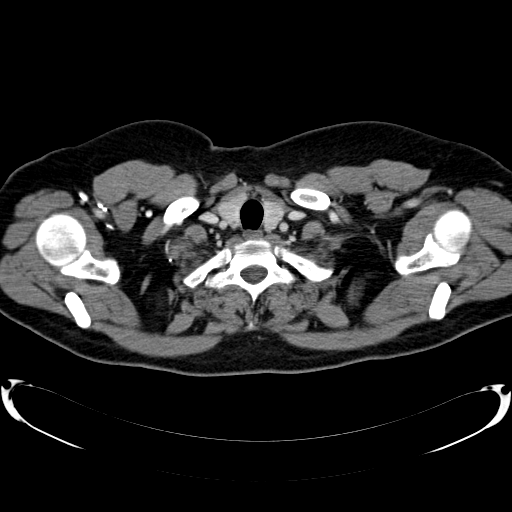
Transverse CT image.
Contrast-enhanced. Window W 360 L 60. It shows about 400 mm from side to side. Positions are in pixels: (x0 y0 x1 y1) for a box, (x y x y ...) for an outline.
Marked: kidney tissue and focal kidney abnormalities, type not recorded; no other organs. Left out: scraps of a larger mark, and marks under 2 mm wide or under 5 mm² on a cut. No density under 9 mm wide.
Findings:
The slice lies above the level of the kidneys, by roughly 28 cm; no kidney tissue is cut.